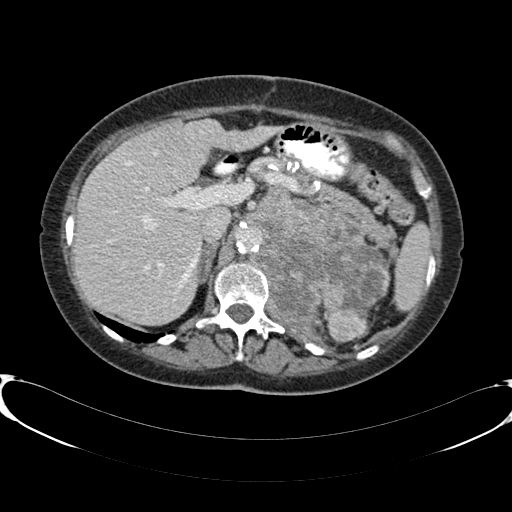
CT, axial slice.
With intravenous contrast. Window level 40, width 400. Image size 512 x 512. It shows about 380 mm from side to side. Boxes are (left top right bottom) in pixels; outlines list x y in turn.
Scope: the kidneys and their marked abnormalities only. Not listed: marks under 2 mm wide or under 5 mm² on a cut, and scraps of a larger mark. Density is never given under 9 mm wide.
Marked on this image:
The slice lies above the level of the kidney, by less than 3 cm; no kidney tissue is cut.